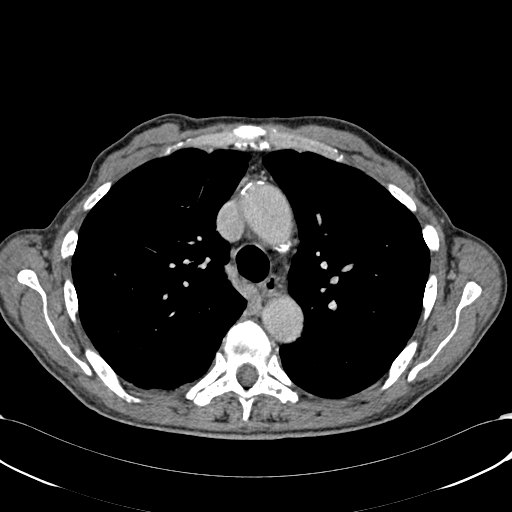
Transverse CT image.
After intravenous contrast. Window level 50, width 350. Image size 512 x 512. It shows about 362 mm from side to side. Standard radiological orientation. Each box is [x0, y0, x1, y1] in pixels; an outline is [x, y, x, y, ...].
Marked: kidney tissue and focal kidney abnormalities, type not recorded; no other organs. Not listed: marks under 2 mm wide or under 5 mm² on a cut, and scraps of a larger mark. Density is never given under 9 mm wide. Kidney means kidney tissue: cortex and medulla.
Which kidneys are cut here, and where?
The slice lies above the level of the kidneys, by roughly 19 cm; no kidney tissue is cut.
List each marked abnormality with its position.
None.